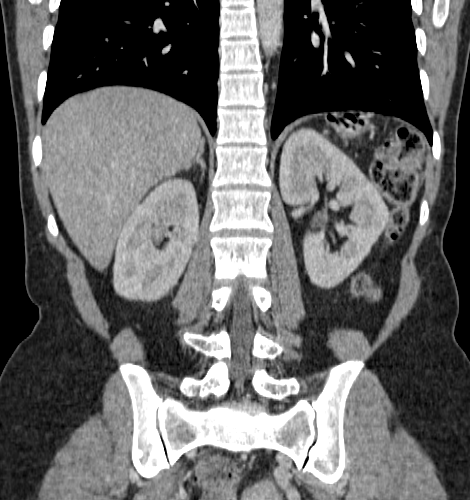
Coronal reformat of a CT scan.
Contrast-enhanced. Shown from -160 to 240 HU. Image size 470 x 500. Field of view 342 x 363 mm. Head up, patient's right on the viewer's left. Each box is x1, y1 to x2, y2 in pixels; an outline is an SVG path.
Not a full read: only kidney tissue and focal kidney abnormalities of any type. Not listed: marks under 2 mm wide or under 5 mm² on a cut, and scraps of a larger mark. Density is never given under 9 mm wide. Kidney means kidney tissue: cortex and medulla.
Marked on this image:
Right kidney tissue: outline M168 178H184L186 180H190L195 188L199 211V235L195 247L193 249V254L179 281L167 295L157 301H140L138 299H125L115 291L113 285L115 252L117 242L120 236V231L123 228L132 211L146 197L149 192Z. Left kidney tissue: outline M303 128H310L318 132L332 144L341 149L348 158L370 180L374 182V185L385 202L389 213V225L380 234L376 244L371 247V251L344 281L339 283L332 289H321L311 281L307 275L304 266L305 259L302 250L308 237L317 233L319 235H323L326 238L327 249L330 252H337L342 247V244L347 240L353 228V223L349 219V216L354 211L351 207L343 206L339 202L335 195L338 191V186L336 184H331L328 182L325 176L324 177L322 182L315 183L317 186V194L313 202H309L307 204H285L279 188V171L281 157L284 151L285 143L289 136Z.
No abnormality is recorded in either kidney on this cut.